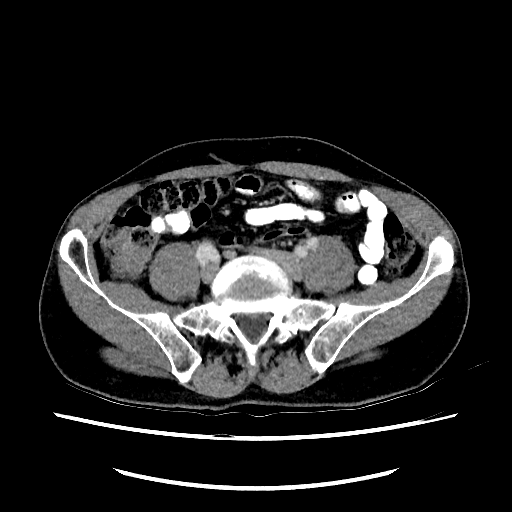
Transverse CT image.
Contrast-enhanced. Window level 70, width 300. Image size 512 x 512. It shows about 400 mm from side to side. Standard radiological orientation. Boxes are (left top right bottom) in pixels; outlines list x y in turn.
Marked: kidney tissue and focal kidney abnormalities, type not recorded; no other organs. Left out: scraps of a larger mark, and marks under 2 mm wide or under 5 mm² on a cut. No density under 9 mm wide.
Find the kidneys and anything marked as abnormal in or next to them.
The slice lies below the level of the kidneys, by roughly 7 cm; no kidney tissue is cut.